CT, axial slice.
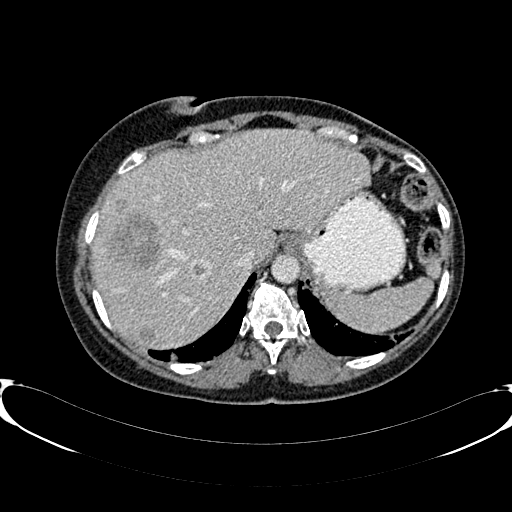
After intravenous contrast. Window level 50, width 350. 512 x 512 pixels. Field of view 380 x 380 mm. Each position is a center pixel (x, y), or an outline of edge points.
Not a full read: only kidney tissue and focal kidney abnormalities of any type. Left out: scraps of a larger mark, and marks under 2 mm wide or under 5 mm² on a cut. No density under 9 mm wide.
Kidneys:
The slice lies above the level of the kidneys, by less than 3 cm; no kidney tissue is cut.